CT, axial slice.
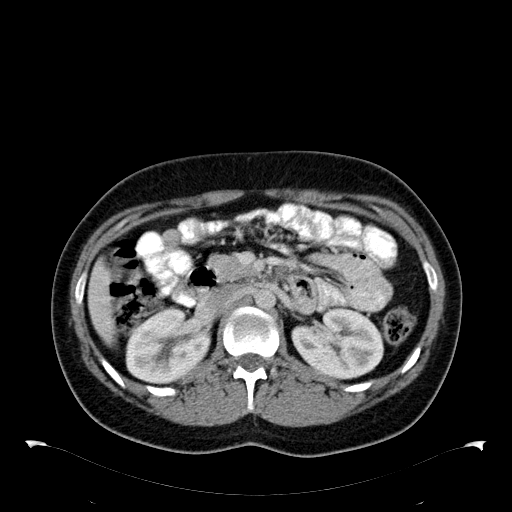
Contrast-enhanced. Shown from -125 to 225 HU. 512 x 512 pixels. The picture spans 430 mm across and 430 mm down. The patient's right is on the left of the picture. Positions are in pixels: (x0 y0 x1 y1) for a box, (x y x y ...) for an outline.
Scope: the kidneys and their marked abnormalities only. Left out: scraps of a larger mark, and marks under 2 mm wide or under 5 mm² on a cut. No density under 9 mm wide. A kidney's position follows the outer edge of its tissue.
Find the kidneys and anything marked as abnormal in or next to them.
The right renal parenchyma is at (124 306 212 385), cut through its mid portion. Left kidney tissue: (290 308 385 382), at the level of its mid portion.
No focal abnormality is marked in either kidney on this image.